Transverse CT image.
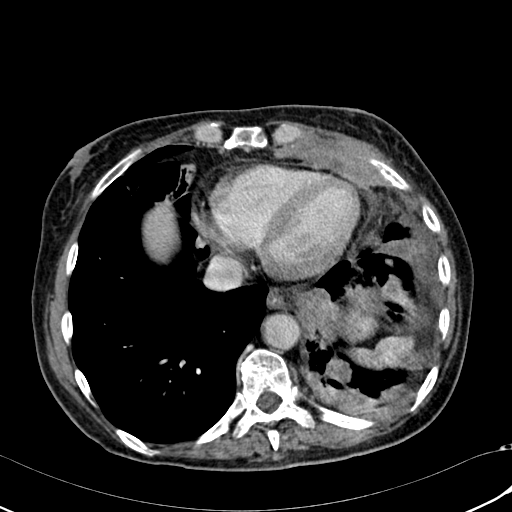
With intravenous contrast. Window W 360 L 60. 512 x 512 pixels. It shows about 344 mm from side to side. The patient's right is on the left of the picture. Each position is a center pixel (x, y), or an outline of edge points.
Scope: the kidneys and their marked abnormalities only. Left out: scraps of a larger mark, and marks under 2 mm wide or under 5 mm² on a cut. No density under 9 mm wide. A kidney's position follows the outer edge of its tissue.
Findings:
This slice is about 6 cm above the level of the kidneys and shows no kidney.